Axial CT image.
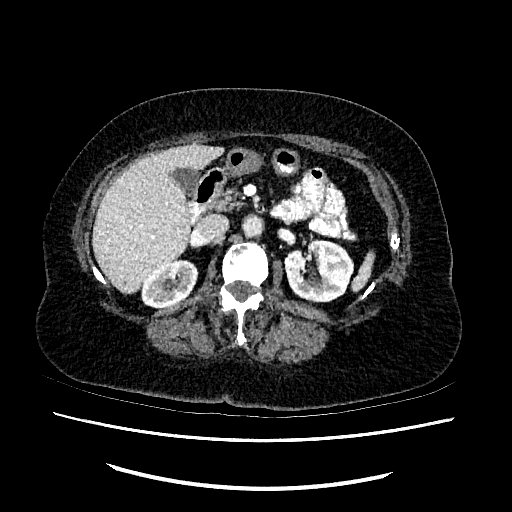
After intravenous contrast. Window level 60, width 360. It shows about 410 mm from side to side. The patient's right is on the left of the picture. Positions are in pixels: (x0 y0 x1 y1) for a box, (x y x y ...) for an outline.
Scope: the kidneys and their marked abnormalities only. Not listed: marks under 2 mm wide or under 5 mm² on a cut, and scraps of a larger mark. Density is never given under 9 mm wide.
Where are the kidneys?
The right renal parenchyma is at (140 258 200 310); the slice crosses its upper pole. Left kidney tissue: (283 239 355 304).
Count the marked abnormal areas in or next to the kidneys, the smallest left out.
None.
No focal abnormality is recorded in either kidney on this cut.